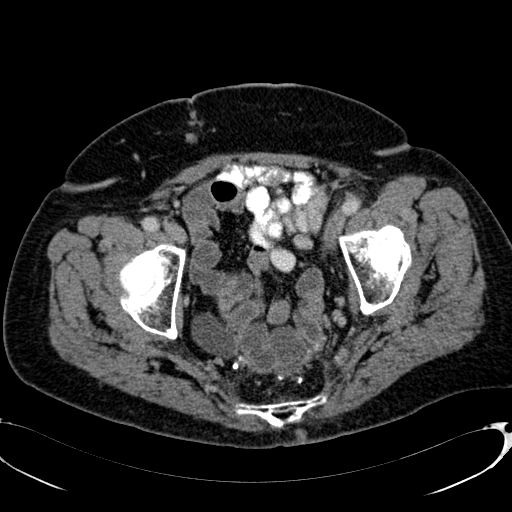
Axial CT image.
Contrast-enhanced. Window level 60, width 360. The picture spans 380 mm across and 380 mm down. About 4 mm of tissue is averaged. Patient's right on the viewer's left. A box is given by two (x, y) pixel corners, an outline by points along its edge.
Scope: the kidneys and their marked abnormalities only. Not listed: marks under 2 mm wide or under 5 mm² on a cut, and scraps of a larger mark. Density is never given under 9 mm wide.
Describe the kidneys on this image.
No kidney is on this slice, which lies roughly 10 cm below the level of the kidneys.